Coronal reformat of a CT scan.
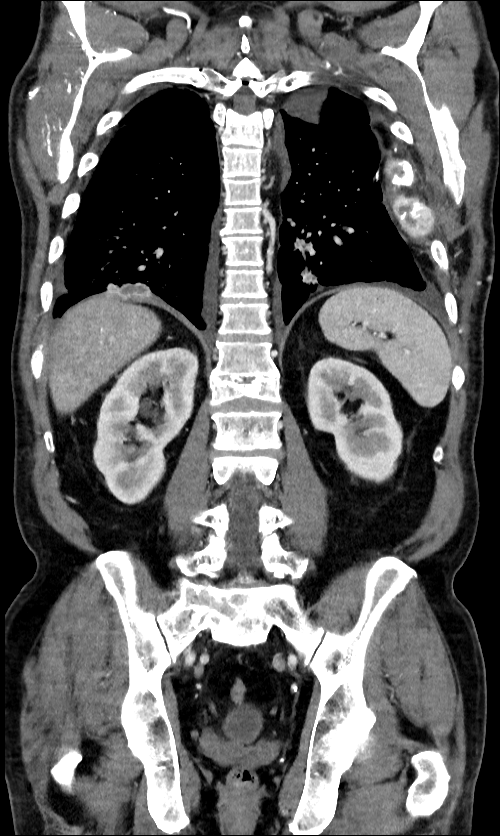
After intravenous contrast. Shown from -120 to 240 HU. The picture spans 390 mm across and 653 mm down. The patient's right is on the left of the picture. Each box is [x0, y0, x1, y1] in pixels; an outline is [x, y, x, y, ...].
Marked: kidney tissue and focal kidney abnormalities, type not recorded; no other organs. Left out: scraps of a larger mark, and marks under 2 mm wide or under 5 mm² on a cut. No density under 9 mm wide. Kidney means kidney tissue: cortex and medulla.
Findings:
The right renal parenchyma is at [92, 345, 200, 506]. Left kidney tissue: [306, 355, 404, 484].
Focal lesion of the left kidney, at [388, 401, 394, 406]; under 5 mm on this cut.
No focal abnormality is marked in the right kidney on this image.